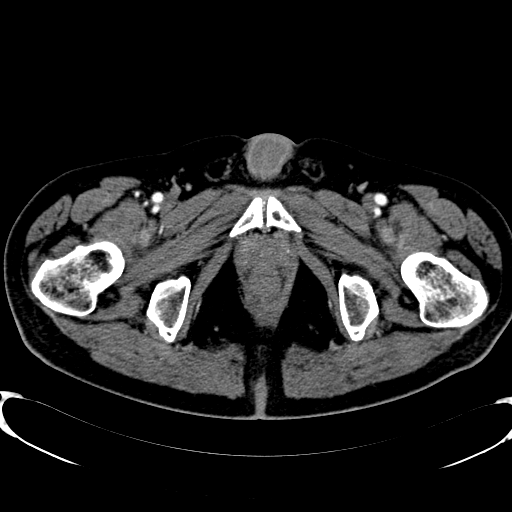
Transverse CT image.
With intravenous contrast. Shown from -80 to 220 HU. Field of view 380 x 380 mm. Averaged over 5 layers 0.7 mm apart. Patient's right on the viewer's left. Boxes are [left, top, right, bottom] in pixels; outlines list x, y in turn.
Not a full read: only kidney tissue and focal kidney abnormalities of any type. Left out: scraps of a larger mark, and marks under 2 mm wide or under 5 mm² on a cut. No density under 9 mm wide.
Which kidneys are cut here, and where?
This slice is about 23 cm below the level of the kidneys and shows no kidney.
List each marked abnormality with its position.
None.